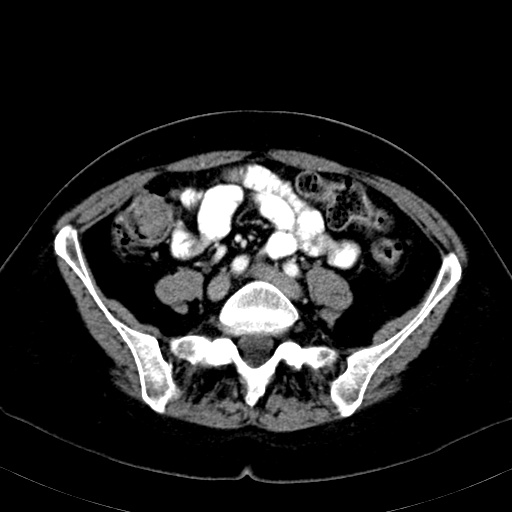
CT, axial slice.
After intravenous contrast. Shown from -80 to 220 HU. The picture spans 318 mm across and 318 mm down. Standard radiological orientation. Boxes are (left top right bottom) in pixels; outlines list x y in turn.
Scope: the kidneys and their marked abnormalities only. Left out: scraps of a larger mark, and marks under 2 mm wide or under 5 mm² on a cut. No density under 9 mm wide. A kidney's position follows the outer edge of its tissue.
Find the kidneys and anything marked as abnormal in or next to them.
No kidney is on this slice, which lies about 7 cm below the level of the kidneys.